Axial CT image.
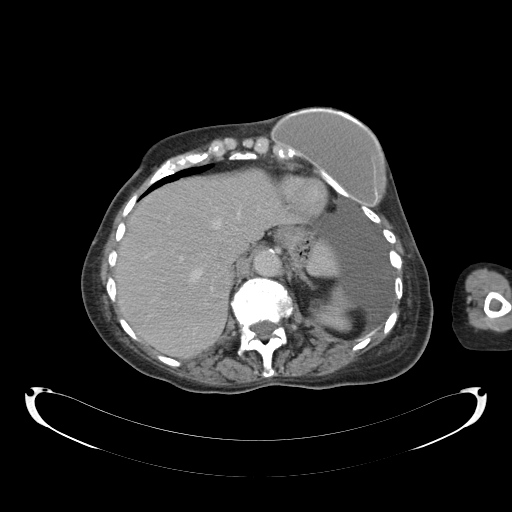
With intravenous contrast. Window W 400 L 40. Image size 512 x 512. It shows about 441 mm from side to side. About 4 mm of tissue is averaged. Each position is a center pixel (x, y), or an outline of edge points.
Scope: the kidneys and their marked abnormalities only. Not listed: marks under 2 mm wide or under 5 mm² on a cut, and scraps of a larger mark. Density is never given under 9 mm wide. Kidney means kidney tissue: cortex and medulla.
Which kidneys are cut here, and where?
The right kidney is not seen on this cut. Left kidney tissue: outline (321, 311) (331, 312) (345, 316) (350, 320) (351, 323) (350, 330) (348, 331) (337, 331) (329, 326) (323, 325) (321, 323) (319, 317) (319, 313), at the level of its upper pole.
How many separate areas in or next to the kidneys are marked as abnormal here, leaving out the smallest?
One.
- Lesion of the left kidney, anteromedial part, 7 mm, at center (316, 306).